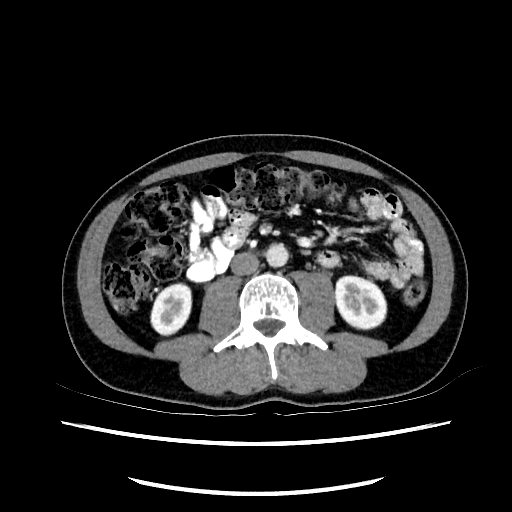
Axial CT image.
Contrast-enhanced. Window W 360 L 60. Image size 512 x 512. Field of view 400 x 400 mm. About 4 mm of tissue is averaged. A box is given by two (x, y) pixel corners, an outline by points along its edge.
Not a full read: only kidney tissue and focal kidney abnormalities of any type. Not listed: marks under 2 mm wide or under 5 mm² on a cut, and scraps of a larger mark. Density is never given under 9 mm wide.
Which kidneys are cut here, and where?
The right renal parenchyma is at (150, 282)-(194, 337); the slice crosses its lower third. The left renal parenchyma is at (333, 274)-(389, 332), at the level of its lower third.
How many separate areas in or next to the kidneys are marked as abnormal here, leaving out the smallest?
None.
No focal abnormality is marked in either kidney on this image.